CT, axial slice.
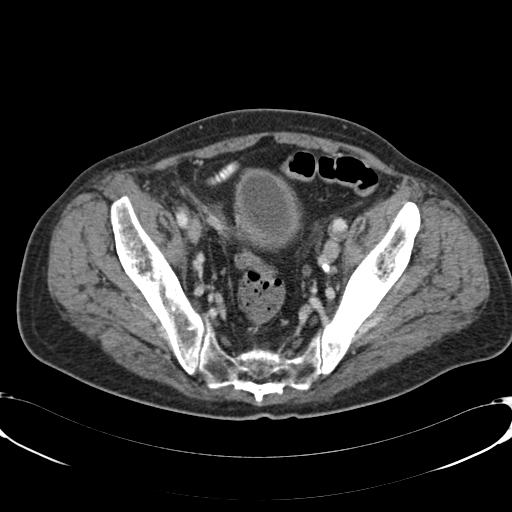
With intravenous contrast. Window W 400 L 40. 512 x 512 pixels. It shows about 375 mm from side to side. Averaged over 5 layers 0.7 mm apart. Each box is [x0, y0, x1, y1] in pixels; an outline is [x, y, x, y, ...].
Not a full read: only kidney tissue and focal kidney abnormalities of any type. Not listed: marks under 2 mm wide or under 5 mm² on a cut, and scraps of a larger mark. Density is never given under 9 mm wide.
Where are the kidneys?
The slice lies below the level of the kidneys, by about 12 cm; no kidney tissue is cut.
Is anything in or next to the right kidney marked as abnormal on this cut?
No.
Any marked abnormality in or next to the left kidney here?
No.